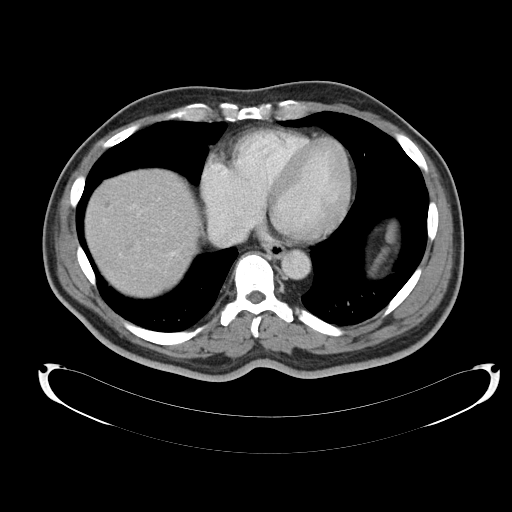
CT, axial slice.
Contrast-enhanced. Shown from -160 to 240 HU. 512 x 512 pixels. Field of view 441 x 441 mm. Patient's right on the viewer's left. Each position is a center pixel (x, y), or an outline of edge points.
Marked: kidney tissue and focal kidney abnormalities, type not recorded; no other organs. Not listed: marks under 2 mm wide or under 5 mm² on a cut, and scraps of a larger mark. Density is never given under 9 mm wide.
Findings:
No kidney is on this slice, which lies roughly 6 cm above the level of the kidneys.